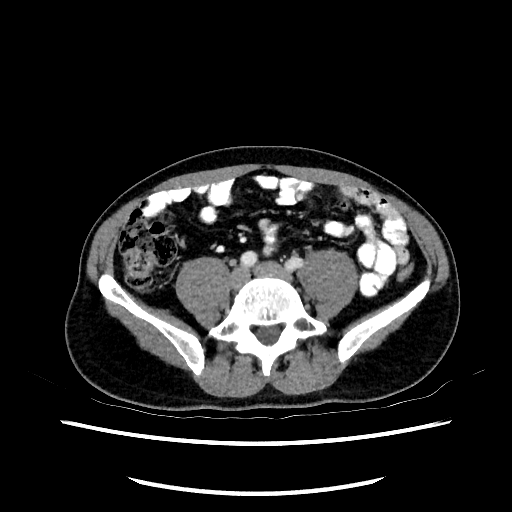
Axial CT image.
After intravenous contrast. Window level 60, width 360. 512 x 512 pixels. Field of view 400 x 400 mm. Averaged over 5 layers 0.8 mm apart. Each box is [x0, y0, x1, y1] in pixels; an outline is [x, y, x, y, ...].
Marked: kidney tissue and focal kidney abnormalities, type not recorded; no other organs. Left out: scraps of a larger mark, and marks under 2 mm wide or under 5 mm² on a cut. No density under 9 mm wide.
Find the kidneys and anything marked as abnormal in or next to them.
No kidney is on this slice, which lies about 5 cm below the level of the kidneys.